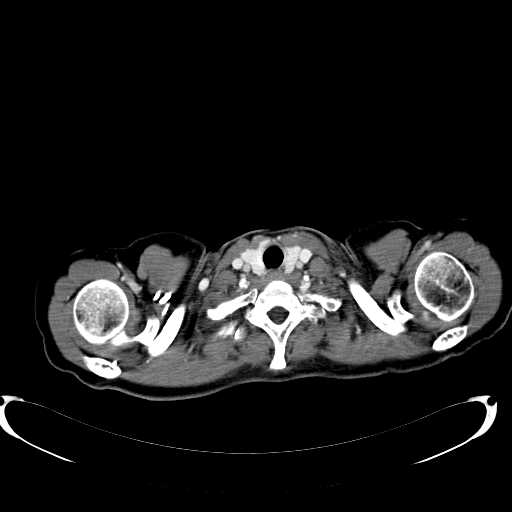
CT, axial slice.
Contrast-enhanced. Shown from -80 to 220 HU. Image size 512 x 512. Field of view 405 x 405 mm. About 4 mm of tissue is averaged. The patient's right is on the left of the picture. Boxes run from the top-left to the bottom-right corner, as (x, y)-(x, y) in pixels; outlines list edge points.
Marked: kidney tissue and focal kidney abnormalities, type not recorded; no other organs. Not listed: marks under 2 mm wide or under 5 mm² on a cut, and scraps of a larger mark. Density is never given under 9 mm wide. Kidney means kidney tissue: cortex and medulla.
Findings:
The slice lies above the level of the kidney, by roughly 27 cm; no kidney tissue is cut.